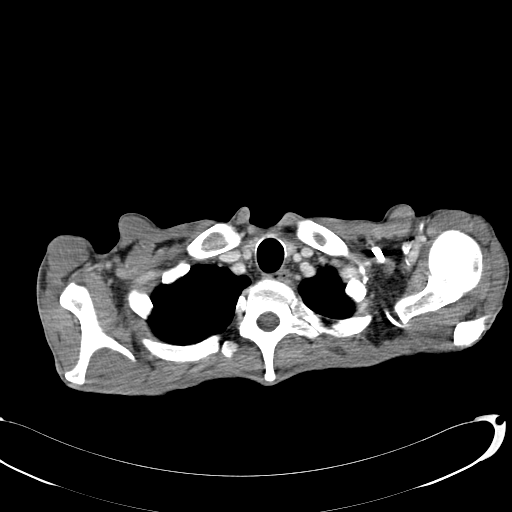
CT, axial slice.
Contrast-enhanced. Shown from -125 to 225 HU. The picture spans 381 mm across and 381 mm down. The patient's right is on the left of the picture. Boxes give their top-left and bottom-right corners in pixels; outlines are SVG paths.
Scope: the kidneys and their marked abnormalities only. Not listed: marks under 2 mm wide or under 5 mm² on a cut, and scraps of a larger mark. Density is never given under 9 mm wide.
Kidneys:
The slice lies above the level of the kidney, by about 31 cm; no kidney tissue is cut.